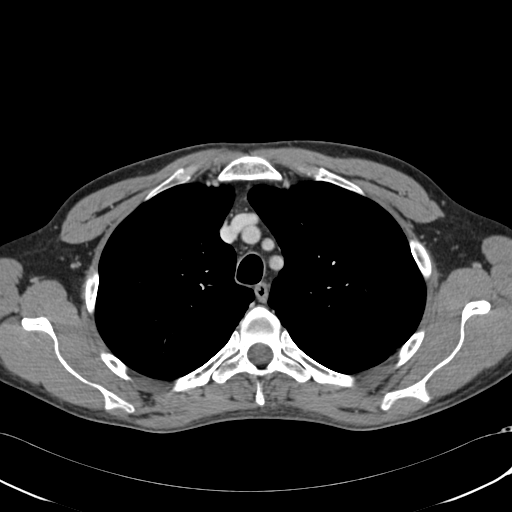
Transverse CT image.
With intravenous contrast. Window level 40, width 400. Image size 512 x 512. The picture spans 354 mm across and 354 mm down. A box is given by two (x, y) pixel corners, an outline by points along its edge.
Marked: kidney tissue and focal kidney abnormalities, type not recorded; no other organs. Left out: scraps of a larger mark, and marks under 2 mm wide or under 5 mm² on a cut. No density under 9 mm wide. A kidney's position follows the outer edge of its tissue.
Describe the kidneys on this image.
The slice lies above the level of the kidneys, by about 24 cm; no kidney tissue is cut.